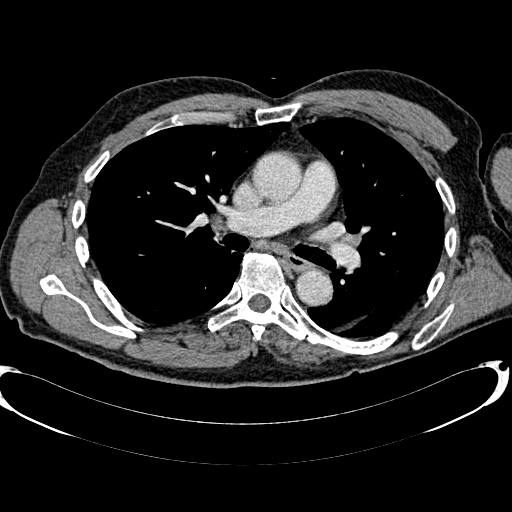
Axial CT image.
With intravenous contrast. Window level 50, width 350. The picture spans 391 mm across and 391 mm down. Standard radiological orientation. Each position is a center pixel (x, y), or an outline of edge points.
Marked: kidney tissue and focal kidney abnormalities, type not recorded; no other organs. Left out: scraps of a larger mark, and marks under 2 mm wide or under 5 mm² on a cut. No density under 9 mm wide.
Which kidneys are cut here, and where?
No kidney is on this slice, which lies about 16 cm above the level of the kidneys.
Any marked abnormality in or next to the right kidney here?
No.
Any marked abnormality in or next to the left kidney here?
No.